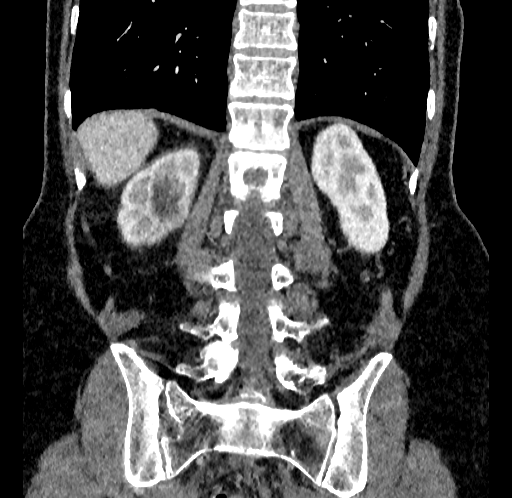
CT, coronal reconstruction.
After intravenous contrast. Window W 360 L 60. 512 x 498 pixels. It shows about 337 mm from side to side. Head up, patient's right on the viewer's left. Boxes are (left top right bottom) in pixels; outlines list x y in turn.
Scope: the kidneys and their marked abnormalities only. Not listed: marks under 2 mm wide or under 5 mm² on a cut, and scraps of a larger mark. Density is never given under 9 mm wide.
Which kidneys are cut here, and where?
Right kidney tissue: outline (186 147 193 147 198 151 201 157 201 169 199 172 198 183 196 185 196 191 191 202 190 211 181 228 171 232 162 242 152 244 150 246 136 248 125 242 122 237 122 232 117 223 117 217 119 214 120 207 122 205 123 192 129 181 139 171 148 167 156 159 165 153 171 153 177 149). Left kidney tissue: outline (339 123 345 123 353 128 354 131 359 135 365 149 371 157 377 169 377 172 383 184 384 193 386 195 387 201 387 217 390 223 390 231 386 246 377 255 364 254 350 245 347 238 343 234 342 227 340 225 339 214 336 208 319 187 313 174 314 144 316 142 318 135 326 127 337 125).
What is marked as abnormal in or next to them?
No abnormality is recorded in either kidney on this cut.